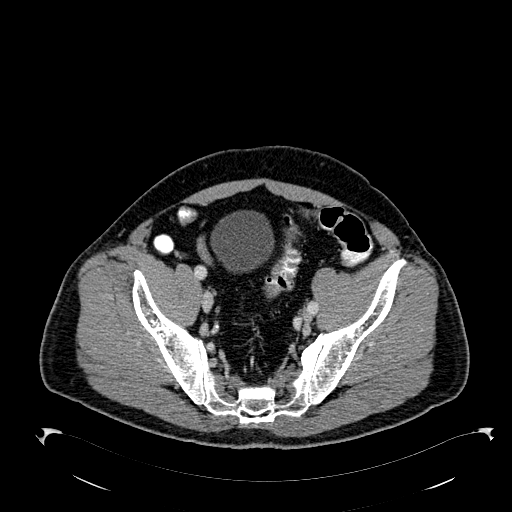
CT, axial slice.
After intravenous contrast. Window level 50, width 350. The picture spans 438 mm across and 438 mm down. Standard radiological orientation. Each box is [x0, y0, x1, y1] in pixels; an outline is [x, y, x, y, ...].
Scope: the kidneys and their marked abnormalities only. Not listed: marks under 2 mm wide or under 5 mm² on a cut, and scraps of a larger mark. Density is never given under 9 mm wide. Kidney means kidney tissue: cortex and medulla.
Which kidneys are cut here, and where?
This slice is about 9 cm below the level of the kidneys and shows no kidney.
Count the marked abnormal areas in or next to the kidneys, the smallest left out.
None.